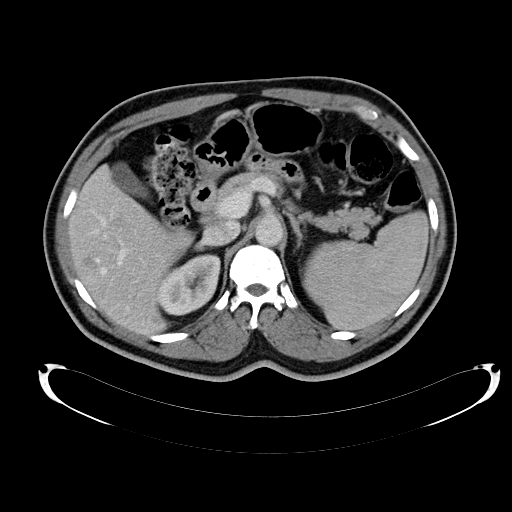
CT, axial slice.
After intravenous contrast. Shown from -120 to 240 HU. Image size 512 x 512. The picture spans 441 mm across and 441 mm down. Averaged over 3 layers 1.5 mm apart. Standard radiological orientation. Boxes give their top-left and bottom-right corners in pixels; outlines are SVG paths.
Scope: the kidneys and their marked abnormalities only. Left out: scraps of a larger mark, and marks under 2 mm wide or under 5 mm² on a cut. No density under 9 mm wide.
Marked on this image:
Right kidney tissue: x1=158 y1=254 x2=222 y2=317; the slice crosses its upper pole. The left kidney is not seen on this cut.
No focal abnormality is marked in the right kidney on this image.